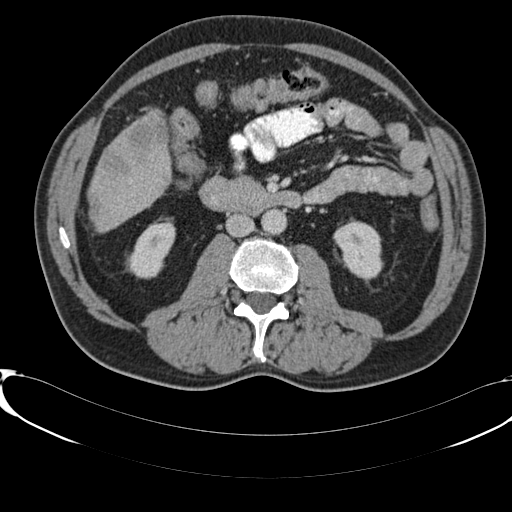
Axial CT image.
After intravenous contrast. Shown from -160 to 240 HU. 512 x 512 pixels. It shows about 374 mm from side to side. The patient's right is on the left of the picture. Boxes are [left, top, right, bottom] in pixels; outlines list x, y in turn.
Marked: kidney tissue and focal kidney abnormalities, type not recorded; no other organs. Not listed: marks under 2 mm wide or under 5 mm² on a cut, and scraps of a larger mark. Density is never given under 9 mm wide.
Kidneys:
The right renal parenchyma is at [128, 220, 179, 280], cut through its lower pole. The left renal parenchyma is at [332, 220, 385, 281], cut through its lower pole.
No focal lesion is recorded in either kidney on this cut.